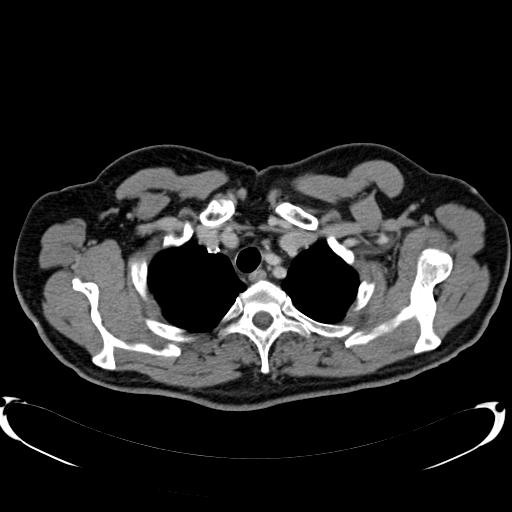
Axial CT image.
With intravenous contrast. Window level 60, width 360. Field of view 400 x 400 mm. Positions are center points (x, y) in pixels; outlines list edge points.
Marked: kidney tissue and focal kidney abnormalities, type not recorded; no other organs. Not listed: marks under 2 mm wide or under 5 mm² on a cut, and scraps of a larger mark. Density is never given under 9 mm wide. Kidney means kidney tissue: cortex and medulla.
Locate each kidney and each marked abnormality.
This slice is about 21 cm above the level of the kidneys and shows no kidney.